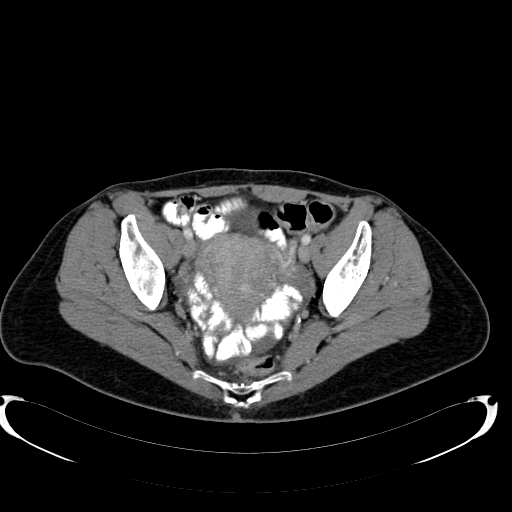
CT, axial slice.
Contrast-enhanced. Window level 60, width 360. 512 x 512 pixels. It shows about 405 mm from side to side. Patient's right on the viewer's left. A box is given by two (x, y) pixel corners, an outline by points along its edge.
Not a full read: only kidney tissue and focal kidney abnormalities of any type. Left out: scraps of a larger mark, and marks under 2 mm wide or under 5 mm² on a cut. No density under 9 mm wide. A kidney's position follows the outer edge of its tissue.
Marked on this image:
This slice is roughly 13 cm below the level of the kidney and shows no kidney.